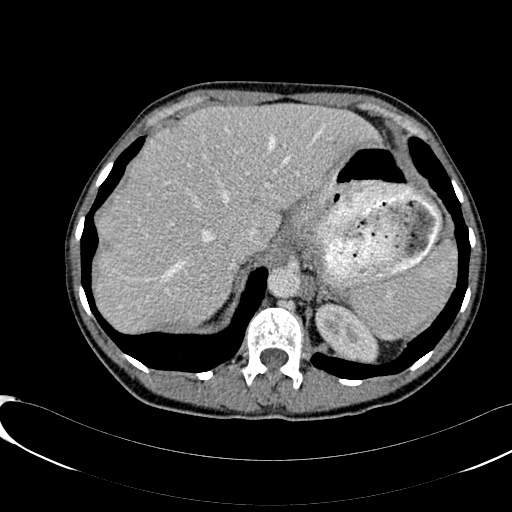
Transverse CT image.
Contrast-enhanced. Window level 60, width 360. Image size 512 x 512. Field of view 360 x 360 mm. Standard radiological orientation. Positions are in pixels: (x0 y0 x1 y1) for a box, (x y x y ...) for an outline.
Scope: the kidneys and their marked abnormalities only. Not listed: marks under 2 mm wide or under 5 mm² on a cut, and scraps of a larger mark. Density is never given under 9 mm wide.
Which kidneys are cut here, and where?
This cut lies at the very end of the right kidney. Left kidney (314 303 380 362); the slice crosses its upper pole.
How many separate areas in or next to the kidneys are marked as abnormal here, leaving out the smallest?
None.
No lesion is recorded in the left kidney on this cut.